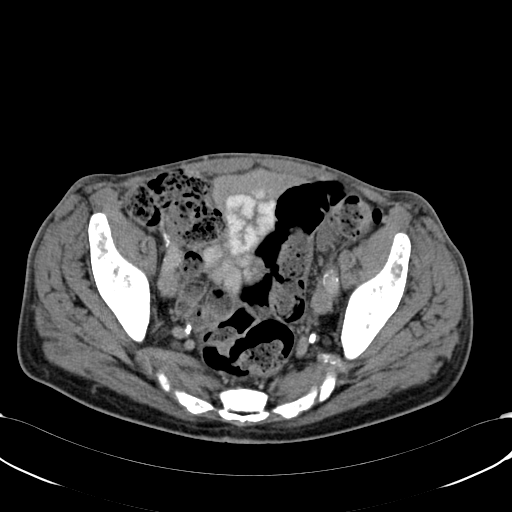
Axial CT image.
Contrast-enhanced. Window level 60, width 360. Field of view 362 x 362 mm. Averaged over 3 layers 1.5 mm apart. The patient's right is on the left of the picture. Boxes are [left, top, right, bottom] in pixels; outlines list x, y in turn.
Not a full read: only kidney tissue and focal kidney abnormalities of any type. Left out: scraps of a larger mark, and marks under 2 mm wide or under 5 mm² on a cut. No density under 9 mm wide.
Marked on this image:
This slice is about 11 cm below the level of the kidneys and shows no kidney.